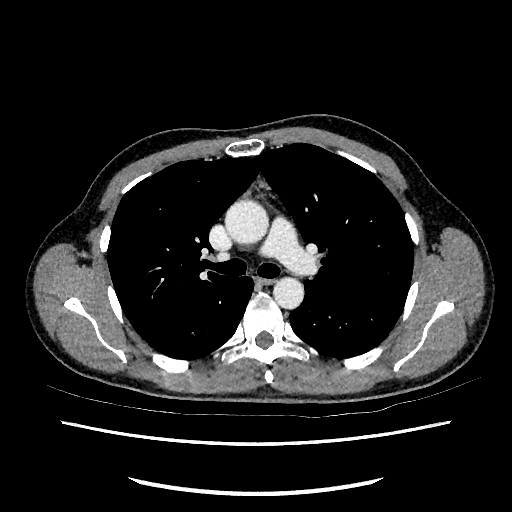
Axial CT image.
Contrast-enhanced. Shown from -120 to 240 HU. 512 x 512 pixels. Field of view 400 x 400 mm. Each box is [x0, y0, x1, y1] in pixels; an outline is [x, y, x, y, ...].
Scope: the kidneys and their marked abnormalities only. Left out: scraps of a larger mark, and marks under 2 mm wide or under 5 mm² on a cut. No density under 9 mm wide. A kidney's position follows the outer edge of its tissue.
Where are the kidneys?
This slice is roughly 18 cm above the level of the kidneys and shows no kidney.
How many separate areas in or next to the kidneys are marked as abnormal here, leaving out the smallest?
None.